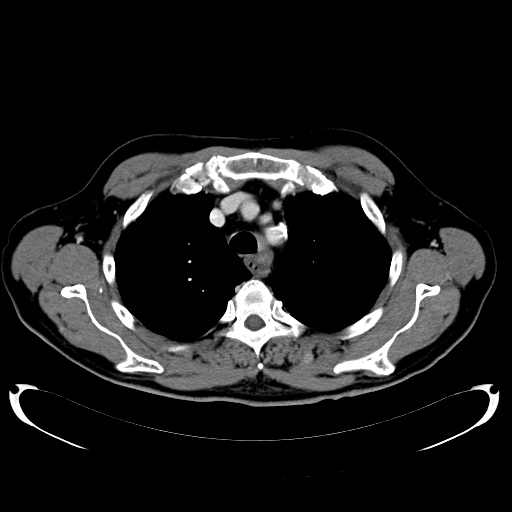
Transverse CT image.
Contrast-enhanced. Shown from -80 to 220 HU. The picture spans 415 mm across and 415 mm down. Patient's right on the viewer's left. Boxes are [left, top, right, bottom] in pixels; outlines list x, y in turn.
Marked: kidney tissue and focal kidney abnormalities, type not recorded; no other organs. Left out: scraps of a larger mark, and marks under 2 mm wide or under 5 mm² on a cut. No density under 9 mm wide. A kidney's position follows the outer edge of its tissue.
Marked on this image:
This slice is about 20 cm above the level of the kidneys and shows no kidney.